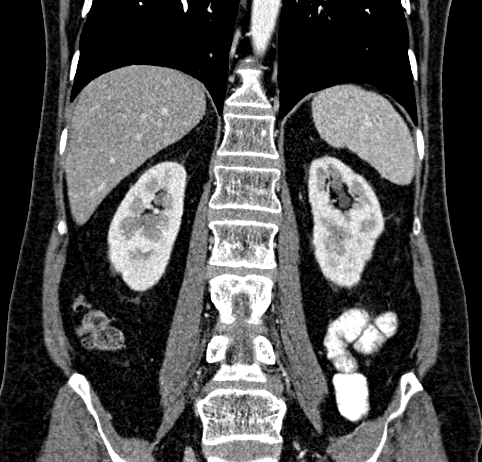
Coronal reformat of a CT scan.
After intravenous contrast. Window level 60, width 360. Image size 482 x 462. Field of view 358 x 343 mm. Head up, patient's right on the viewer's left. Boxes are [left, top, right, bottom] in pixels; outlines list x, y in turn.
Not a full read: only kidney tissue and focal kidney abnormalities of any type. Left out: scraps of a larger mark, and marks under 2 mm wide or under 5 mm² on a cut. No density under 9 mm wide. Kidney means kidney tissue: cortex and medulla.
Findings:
The right renal parenchyma is at [106, 159, 188, 292]. The left renal parenchyma is at [307, 155, 386, 289].
No focal abnormality is marked in either kidney on this image.